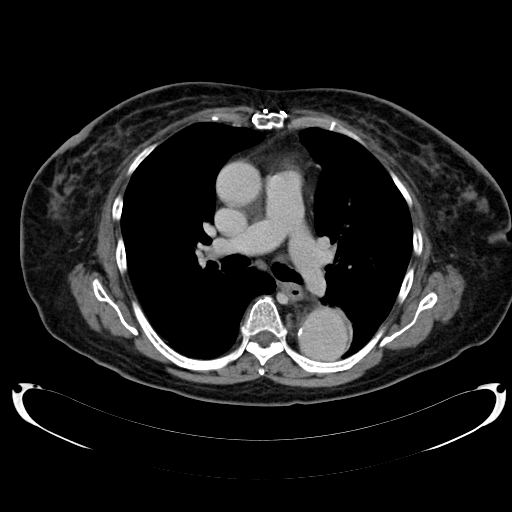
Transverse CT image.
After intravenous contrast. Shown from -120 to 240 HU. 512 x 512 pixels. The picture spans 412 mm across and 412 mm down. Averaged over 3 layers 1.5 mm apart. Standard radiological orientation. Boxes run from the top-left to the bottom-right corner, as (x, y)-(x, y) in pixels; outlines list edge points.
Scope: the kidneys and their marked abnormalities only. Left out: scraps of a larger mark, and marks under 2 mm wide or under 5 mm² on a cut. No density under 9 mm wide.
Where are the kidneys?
The slice lies above the level of the kidneys, by roughly 15 cm; no kidney tissue is cut.
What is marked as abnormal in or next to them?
None.